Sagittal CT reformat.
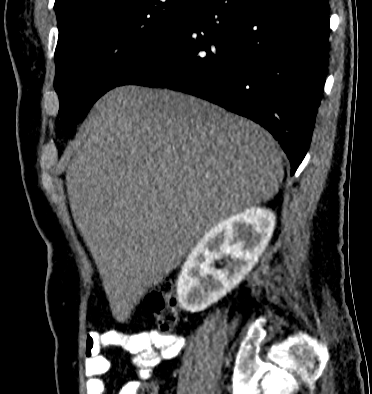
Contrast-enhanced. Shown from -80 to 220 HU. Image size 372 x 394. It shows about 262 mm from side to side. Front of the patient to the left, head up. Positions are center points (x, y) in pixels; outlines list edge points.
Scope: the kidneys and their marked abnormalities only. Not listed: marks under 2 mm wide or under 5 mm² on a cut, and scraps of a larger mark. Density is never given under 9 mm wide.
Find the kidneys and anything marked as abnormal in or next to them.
Right kidney tissue: outline (250, 208) (262, 208) (269, 210) (275, 217) (274, 230) (260, 258) (242, 281) (239, 282) (214, 303) (198, 312) (187, 311) (178, 300) (177, 283) (179, 274) (191, 251) (198, 245) (209, 230) (218, 226) (230, 217) (237, 215) (240, 212).
The right kidney shows no marked focal lesion here.